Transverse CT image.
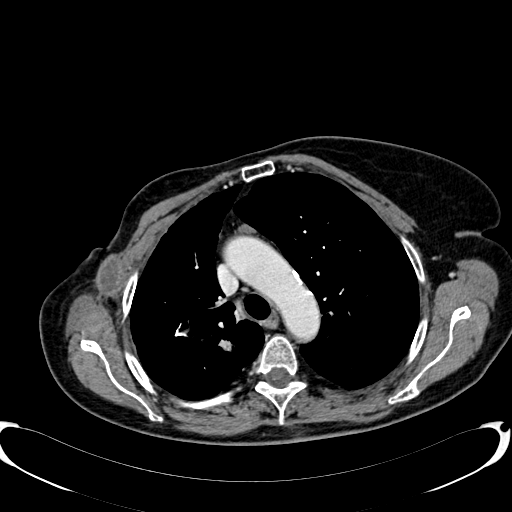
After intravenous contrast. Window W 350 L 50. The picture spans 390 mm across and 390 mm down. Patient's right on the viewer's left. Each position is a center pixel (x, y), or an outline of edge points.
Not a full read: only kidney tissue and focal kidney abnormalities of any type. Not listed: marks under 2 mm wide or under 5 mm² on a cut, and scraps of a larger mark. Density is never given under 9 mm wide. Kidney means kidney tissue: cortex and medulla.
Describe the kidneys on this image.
This slice is roughly 20 cm above the level of the kidney and shows no kidney.